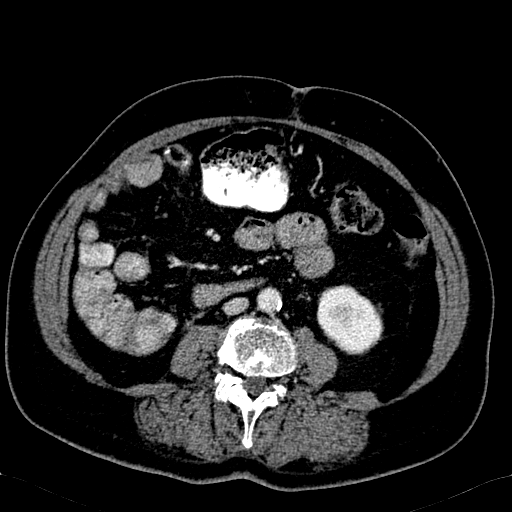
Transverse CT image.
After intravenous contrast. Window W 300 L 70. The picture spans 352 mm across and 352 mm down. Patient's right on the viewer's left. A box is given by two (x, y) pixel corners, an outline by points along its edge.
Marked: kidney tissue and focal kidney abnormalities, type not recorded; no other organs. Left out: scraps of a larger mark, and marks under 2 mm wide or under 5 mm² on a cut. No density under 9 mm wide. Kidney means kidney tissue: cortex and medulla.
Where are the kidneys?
The right kidney is not seen on this cut. Left kidney tissue: (316, 285)-(384, 354), at the level of its lower pole.
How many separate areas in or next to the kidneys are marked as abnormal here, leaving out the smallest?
None.
No abnormality is recorded in the left kidney on this cut.